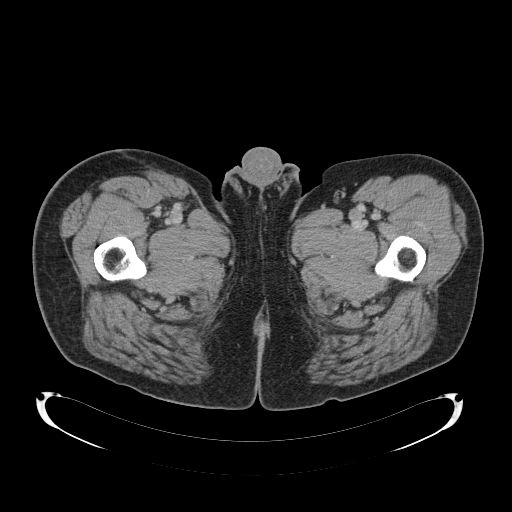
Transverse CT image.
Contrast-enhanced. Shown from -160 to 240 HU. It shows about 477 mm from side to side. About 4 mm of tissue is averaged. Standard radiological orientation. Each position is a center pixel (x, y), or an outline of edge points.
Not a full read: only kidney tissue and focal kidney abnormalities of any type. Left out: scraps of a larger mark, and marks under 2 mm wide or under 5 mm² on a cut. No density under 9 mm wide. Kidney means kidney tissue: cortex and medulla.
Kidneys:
No kidney is on this slice, which lies roughly 28 cm below the level of the kidneys.